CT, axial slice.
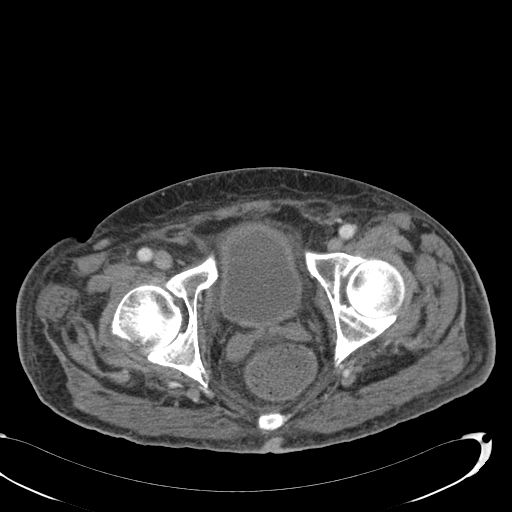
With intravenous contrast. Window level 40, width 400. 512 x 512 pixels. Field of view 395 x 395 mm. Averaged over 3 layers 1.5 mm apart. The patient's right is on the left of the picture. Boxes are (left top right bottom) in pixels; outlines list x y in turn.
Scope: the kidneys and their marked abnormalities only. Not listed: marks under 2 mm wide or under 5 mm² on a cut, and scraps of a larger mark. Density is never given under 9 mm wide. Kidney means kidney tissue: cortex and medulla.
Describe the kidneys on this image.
No kidney is on this slice, which lies roughly 12 cm below the level of the kidneys.